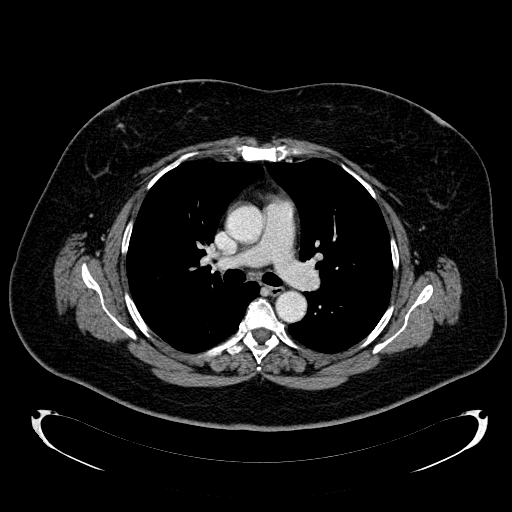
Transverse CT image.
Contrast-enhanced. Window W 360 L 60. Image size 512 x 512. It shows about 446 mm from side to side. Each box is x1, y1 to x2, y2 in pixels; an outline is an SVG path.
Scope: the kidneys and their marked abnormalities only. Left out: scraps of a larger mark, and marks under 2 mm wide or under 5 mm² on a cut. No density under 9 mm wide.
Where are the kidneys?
This slice is about 17 cm above the level of the kidneys and shows no kidney.
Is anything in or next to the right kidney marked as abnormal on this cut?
No.
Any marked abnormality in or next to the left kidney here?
No.